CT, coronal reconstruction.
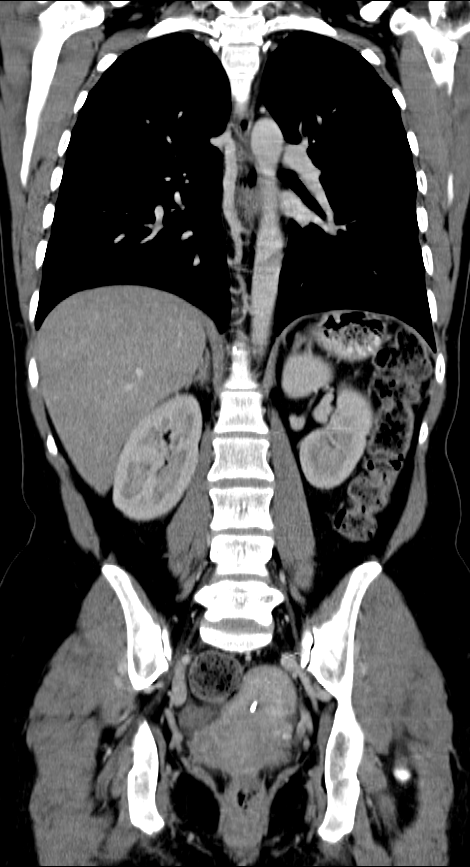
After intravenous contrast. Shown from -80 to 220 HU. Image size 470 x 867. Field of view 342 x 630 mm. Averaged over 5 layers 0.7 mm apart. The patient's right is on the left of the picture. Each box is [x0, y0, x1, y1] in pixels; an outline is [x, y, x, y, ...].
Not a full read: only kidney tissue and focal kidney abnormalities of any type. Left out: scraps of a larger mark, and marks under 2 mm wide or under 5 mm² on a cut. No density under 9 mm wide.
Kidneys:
Right kidney [110, 392, 204, 524]. Left kidney tissue: in two parts, outline [292, 352, 309, 353, 313, 356, 325, 358, 325, 362, 332, 377, 329, 380, 329, 385, 320, 386, 310, 392, 308, 396, 303, 398, 295, 399, 290, 397, 282, 388, 282, 384, 283, 372, 288, 362, 288, 358] and outline [340, 386, 355, 387, 356, 390, 368, 399, 369, 408, 376, 424, 367, 435, 367, 445, 362, 453, 355, 470, 340, 486, 330, 490, 322, 490, 313, 487, 301, 470, 300, 444, 310, 432, 318, 427, 324, 427, 330, 422, 330, 418, 333, 412, 332, 410, 337, 405, 338, 391].
No abnormality is recorded in either kidney on this cut.